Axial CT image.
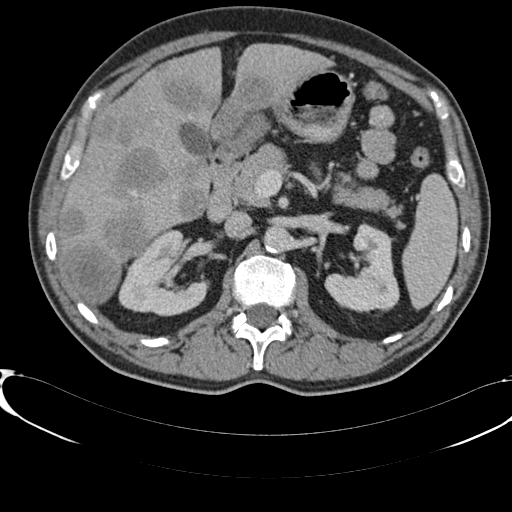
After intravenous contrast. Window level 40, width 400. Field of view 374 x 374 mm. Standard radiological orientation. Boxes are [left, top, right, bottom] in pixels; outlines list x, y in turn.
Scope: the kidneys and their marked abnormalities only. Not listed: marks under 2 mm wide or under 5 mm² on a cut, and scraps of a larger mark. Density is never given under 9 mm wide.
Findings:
Right kidney tissue: outline [171, 231, 178, 231, 182, 235, 181, 249, 179, 250, 175, 260, 172, 262, 170, 270, 167, 272, 166, 277, 161, 279, 156, 285, 160, 289, 166, 290, 167, 292, 177, 293, 181, 290, 188, 289, 189, 286, 191, 286, 193, 283, 208, 281, 208, 287, 205, 291, 204, 300, 199, 305, 190, 309, 189, 311, 172, 315, 160, 315, 152, 312, 141, 312, 136, 311, 135, 309, 126, 308, 124, 305, 120, 303, 119, 293, 122, 289, 123, 283, 126, 280, 127, 274, 129, 273, 130, 267, 133, 265, 134, 261, 139, 259, 144, 254, 146, 249, 157, 238, 161, 237, 164, 234, 170, 233], cut through its middle third. Left kidney tissue: outline [361, 224, 367, 224, 369, 227, 372, 227, 373, 229, 382, 231, 389, 237, 390, 243, 392, 244, 393, 270, 400, 295, 397, 304, 393, 308, 373, 309, 372, 311, 367, 312, 355, 311, 354, 309, 342, 307, 338, 304, 331, 296, 329, 291, 326, 289, 326, 278, 329, 275, 337, 274, 345, 278, 360, 278, 363, 276, 364, 270, 370, 265, 368, 264, 366, 256, 361, 252, 359, 245, 358, 245, 358, 249, 355, 246, 356, 235], cut through its middle third.
The right kidney shows no marked focal lesion here.